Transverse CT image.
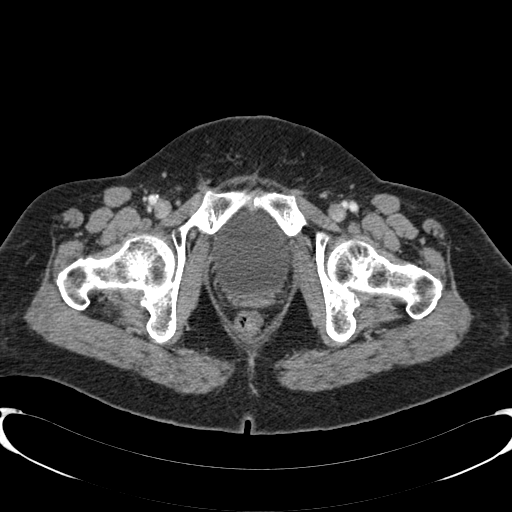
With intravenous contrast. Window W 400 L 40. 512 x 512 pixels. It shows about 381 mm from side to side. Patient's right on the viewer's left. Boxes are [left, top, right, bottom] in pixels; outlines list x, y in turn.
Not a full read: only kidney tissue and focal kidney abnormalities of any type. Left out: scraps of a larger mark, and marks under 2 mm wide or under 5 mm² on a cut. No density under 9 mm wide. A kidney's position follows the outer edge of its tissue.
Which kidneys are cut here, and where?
The slice lies below the level of the kidneys, by roughly 18 cm; no kidney tissue is cut.
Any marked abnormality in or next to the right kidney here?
No.
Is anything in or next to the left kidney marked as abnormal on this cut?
No.